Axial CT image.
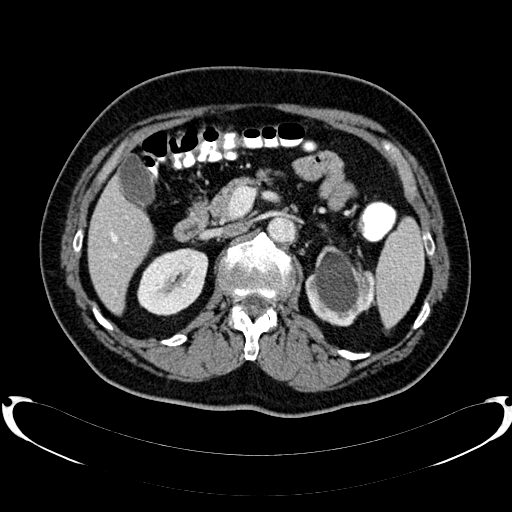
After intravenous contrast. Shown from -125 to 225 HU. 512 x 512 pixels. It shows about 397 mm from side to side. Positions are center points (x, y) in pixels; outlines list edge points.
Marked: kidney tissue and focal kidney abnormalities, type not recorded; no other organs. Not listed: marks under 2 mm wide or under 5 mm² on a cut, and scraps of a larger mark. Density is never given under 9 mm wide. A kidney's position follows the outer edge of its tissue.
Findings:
Right kidney tissue: outline (182, 249) (192, 249) (197, 250) (199, 252) (203, 252) (202, 253) (204, 255) (206, 254) (206, 257) (209, 260) (201, 294) (194, 301) (195, 302) (191, 303) (187, 307) (183, 308) (174, 314) (165, 316) (154, 314) (153, 312) (147, 310) (144, 306) (141, 305) (141, 303) (139, 303) (141, 301) (140, 284) (143, 275) (149, 265) (156, 259) (165, 255) (168, 252) (174, 252), cut through its upper third. Left kidney tissue: outline (367, 272) (372, 273) (373, 275) (373, 301) (368, 309) (357, 316) (351, 324) (346, 326) (336, 325) (328, 321) (322, 320) (313, 312) (306, 292) (306, 280) (308, 277) (315, 275) (316, 276) (316, 284) (321, 300) (327, 306) (341, 311) (352, 306) (356, 302) (360, 280).
No lesion is recorded in either kidney on this cut.